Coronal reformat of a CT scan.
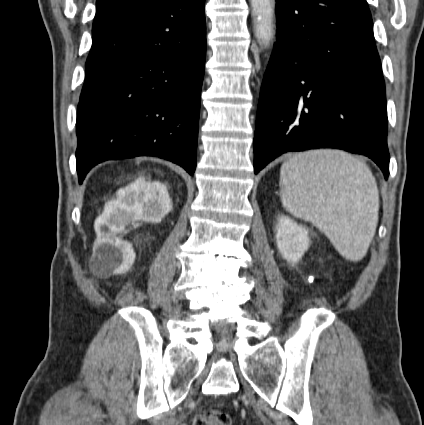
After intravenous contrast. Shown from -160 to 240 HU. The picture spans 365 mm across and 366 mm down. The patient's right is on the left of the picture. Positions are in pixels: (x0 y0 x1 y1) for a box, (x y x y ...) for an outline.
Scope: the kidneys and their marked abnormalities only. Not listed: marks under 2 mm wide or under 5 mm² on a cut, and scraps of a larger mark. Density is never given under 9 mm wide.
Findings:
Right kidney tissue: outline (138 172 143 172 146 176 148 176 150 179 154 181 163 183 171 195 173 207 167 216 158 223 144 223 145 221 143 220 138 223 127 224 127 235 119 235 118 236 127 240 134 248 135 258 130 270 113 275 114 270 121 264 124 257 119 250 111 244 99 244 97 249 95 250 95 256 92 256 93 244 95 239 95 220 102 213 114 190 134 179). The left renal parenchyma is at (270 211 311 265).
Focal abnormality of the right kidney, lateral part, 35 x 27 mm, at (87 243 125 281); average density 5 HU, close to water in density.
Focal abnormality of the right kidney, at (99 224 112 236); seen only at its margin on this cut.